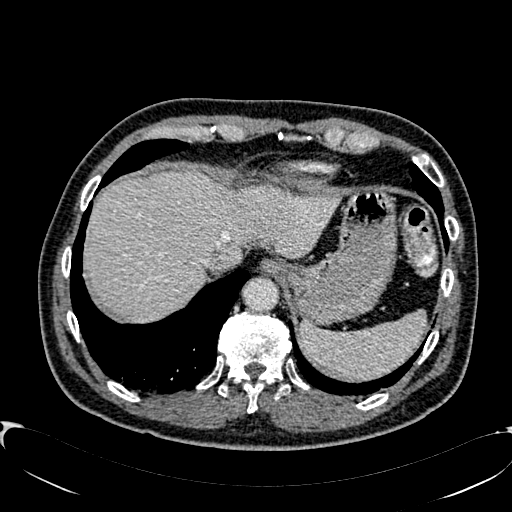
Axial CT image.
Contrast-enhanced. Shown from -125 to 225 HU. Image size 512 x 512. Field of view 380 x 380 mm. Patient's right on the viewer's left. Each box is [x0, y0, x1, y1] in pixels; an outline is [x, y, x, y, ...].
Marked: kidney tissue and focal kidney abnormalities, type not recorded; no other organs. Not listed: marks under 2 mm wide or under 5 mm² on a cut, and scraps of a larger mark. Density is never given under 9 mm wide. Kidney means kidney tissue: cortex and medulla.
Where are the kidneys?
This slice is roughly 3 cm above the level of the kidney and shows no kidney.
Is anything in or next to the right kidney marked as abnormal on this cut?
No.
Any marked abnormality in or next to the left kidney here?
No.